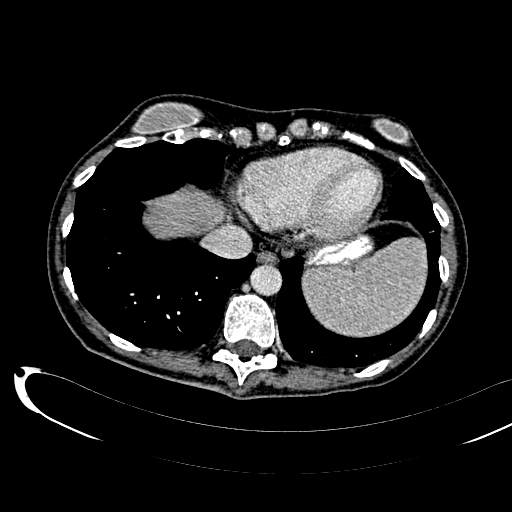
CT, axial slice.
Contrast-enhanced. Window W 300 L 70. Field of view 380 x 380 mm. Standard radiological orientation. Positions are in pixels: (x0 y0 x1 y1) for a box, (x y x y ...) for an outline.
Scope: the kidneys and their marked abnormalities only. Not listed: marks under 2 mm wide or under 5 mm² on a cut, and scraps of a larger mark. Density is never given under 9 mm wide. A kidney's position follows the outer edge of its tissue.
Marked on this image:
The slice lies above the level of the kidneys, by roughly 3 cm; no kidney tissue is cut.